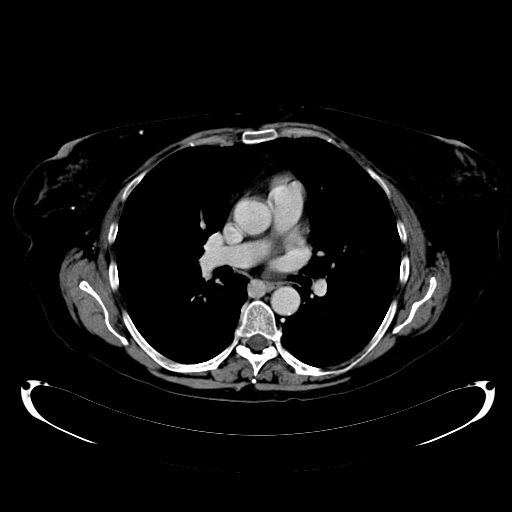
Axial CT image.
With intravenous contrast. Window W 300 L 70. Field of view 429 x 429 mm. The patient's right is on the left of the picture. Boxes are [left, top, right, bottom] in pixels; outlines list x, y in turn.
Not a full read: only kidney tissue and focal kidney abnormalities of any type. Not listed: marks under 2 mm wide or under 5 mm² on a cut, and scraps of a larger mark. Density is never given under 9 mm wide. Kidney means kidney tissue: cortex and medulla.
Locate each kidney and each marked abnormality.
No kidney is on this slice, which lies about 13 cm above the level of the kidney.